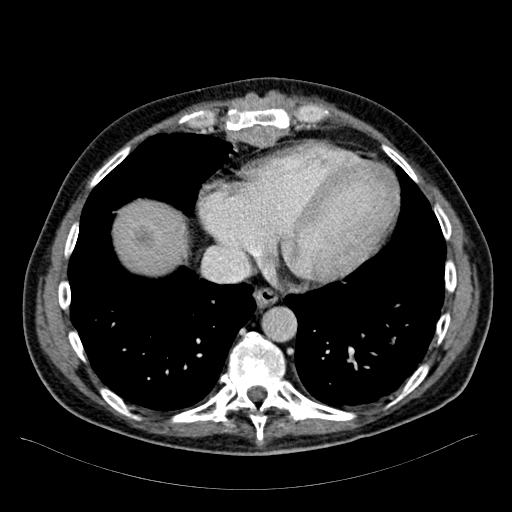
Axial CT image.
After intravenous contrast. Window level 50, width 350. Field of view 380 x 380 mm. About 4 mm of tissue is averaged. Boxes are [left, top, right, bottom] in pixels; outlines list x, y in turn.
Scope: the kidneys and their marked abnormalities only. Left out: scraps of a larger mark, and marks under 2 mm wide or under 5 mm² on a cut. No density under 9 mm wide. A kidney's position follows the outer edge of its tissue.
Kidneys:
This slice is roughly 7 cm above the level of the kidneys and shows no kidney.